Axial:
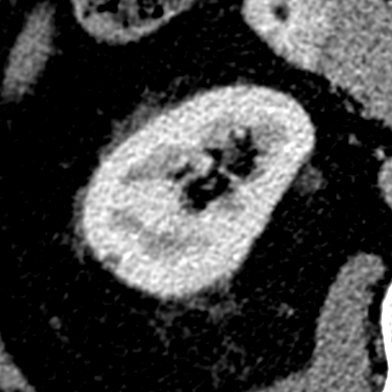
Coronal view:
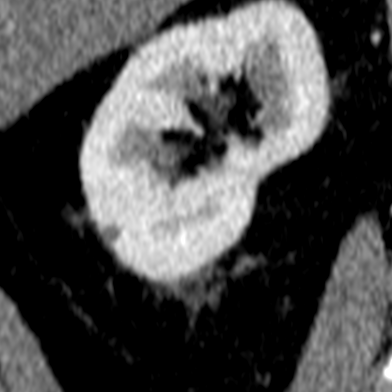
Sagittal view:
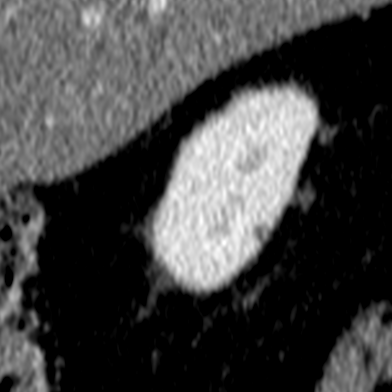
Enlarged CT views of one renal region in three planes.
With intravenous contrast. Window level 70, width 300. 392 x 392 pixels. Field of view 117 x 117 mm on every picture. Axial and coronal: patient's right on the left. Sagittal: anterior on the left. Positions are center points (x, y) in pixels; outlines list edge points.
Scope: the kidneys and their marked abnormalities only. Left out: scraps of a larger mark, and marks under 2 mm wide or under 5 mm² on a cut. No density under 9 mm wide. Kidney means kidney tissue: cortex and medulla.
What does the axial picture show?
Right kidney tissue: outline (224, 86) (264, 86) (290, 97) (308, 115) (313, 125) (316, 148) (303, 163) (295, 182) (280, 199) (267, 225) (252, 245) (238, 270) (191, 293) (184, 295) (151, 295) (146, 290) (137, 288) (118, 272) (115, 272) (114, 268) (120, 262) (120, 256) (118, 254) (107, 254) (104, 259) (100, 259) (87, 241) (84, 230) (84, 201) (89, 190) (89, 183) (94, 173) (120, 141) (144, 125) (147, 125) (167, 110) (195, 97) (200, 92) (209, 89) (219, 89).
| Finding and side | Description | Size on this cut | Attenuation | Position |
|---|---|---|---|---|
| lesion, right kidney | posterolateral part | 6 mm | - | center (111, 261) |
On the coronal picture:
Right kidney tissue: outline (257, 0) (286, 0) (303, 12) (318, 35) (331, 86) (329, 113) (321, 133) (321, 138) (311, 150) (270, 171) (266, 175) (259, 186) (254, 209) (243, 234) (224, 255) (207, 266) (190, 272) (174, 281) (147, 281) (111, 254) (108, 242) (119, 238) (119, 228) (117, 226) (99, 227) (90, 214) (89, 203) (79, 169) (79, 156) (84, 136) (92, 122) (99, 102) (111, 89) (129, 55) (167, 29) (219, 16) (243, 4).
| Finding and side | Description | Size on this cut | Attenuation | Position |
|---|---|---|---|---|
| lesion, right kidney | lateral part | 6 mm | - | center (111, 233) |
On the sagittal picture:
Right kidney tissue: outline (268, 85) (288, 85) (306, 90) (318, 102) (316, 108) (317, 124) (309, 143) (306, 162) (288, 197) (285, 208) (273, 224) (270, 227) (258, 226) (255, 228) (255, 237) (263, 243) (260, 255) (228, 284) (214, 290) (193, 291) (166, 268) (158, 254) (154, 240) (154, 226) (158, 219) (159, 207) (164, 196) (167, 177) (171, 172) (174, 159) (181, 152) (182, 147) (206, 121) (227, 105) (231, 97) (244, 90) (256, 90).
| Finding and side | Description | Size on this cut | Attenuation | Position |
|---|---|---|---|---|
| lesion, right kidney | posterior part | 5 mm | - | center (261, 233) |
Axial center (111, 261), coronal center (111, 233) and sagittal center (261, 233) show the same lesion: right kidney, posterolateral part, at the junction of the lower pole and interpolar region, transverse 5 mm, AP 4 mm, craniocaudal 5 mm.